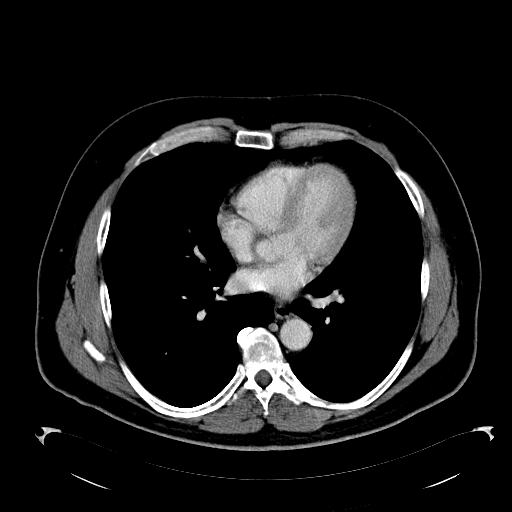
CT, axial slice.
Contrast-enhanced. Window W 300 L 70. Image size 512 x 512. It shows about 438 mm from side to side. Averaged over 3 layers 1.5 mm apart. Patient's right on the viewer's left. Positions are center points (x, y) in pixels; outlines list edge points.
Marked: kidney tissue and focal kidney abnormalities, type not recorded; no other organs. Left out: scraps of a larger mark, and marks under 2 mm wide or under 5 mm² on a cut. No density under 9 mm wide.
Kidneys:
This slice is about 12 cm above the level of the kidneys and shows no kidney.